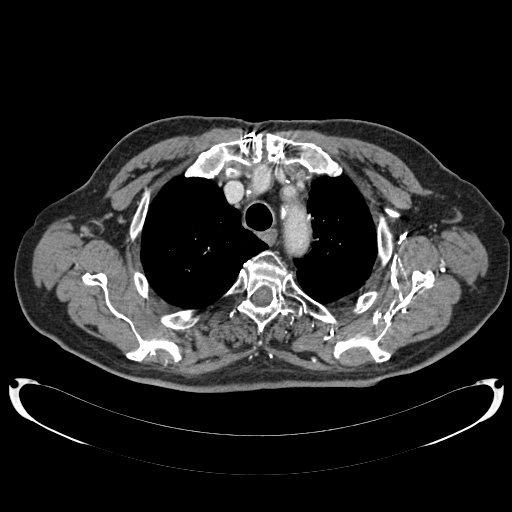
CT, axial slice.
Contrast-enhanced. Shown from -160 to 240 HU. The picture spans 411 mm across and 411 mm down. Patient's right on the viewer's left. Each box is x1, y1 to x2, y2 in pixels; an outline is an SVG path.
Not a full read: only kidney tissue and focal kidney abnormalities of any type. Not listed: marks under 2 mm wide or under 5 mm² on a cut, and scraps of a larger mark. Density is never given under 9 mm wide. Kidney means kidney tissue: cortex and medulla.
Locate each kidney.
No kidney is on this slice, which lies roughly 23 cm above the level of the kidneys.
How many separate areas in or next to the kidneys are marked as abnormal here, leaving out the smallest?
None.